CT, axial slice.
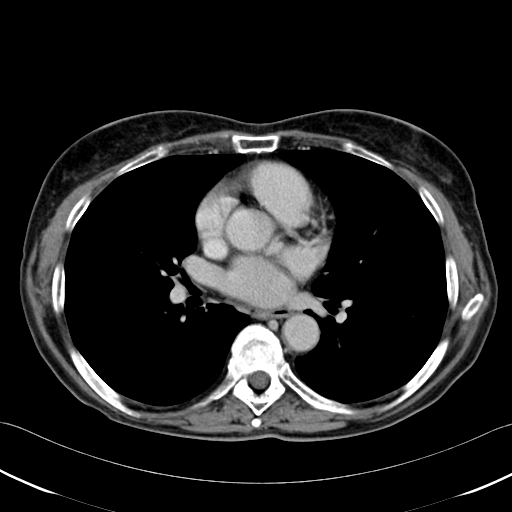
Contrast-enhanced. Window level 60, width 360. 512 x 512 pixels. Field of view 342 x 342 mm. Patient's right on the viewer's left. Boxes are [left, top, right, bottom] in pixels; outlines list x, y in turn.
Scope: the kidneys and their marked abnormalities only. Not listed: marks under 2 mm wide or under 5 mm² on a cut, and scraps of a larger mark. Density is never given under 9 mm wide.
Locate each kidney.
No kidney is on this slice, which lies roughly 13 cm above the level of the kidneys.
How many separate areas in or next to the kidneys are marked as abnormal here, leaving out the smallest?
None.